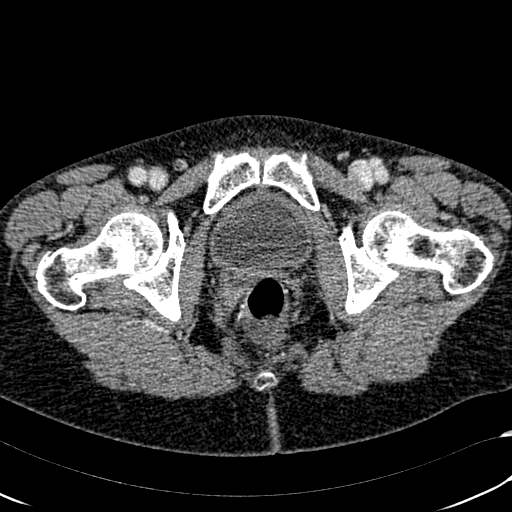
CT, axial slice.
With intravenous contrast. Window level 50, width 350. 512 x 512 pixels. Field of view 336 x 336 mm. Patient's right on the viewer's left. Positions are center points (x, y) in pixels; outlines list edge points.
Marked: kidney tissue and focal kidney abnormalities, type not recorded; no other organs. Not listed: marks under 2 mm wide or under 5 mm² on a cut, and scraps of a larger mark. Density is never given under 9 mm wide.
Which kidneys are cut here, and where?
The slice lies below the level of the kidneys, by about 17 cm; no kidney tissue is cut.
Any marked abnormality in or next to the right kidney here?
No.
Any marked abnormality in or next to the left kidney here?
No.